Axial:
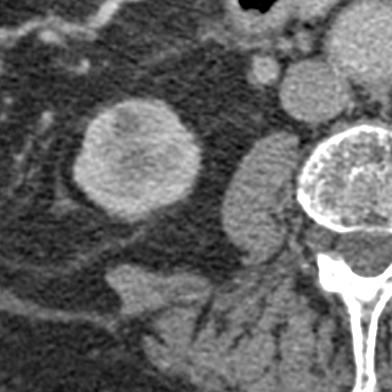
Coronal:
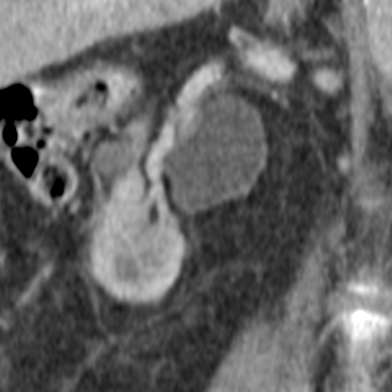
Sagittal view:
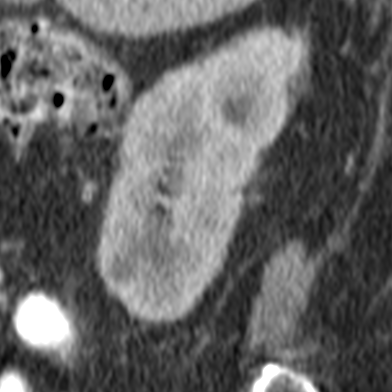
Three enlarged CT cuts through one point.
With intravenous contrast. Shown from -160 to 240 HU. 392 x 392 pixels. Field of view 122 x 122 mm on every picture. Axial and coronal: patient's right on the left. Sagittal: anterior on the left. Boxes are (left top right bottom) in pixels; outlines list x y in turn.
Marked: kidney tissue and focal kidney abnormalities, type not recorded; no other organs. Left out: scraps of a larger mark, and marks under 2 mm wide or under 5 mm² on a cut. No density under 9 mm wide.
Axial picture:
Right kidney tissue: outline (128 97 147 97 149 102 159 102 165 105 173 111 181 126 191 133 194 137 194 142 199 144 199 173 194 176 194 181 191 184 188 195 175 203 172 208 154 211 141 216 138 221 128 221 120 213 102 208 96 200 88 197 88 192 75 181 75 162 80 160 80 152 83 149 88 124 102 110 113 105 117 107 114 114 114 129 118 133 133 133 139 127 140 119 137 112 132 107 124 106), cut through its lower third.
Abnormality of the right kidney, anterior part, 9 x 9 mm, outline (118 107 133 107 137 111 140 118 140 125 139 128 134 133 117 133 114 130 114 113).
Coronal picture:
Right kidney (84 163 190 310).
- Abnormality of the right kidney, 17 x 13 mm, outline (123 137 127 139 126 144 133 156 132 169 121 173 117 177 111 177 102 181 92 180 89 175 89 162 90 153 94 147 101 142).
- Abnormality of the right kidney, lower third, 8 x 6 mm, outline (118 263 137 263 139 264 140 272 137 280 134 282 122 282 120 281 114 269).
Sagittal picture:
Right kidney tissue: outline (260 28 278 28 287 33 301 33 305 39 305 56 302 68 284 83 288 100 283 121 257 164 256 172 242 204 233 236 227 243 221 267 208 290 198 299 197 306 189 315 181 320 155 322 136 320 129 314 126 307 110 295 97 267 97 243 102 235 105 212 117 178 124 168 126 161 123 144 129 116 139 99 160 79 177 68 208 56 217 48 225 46 236 38 255 32).
- The right kidney has an abnormality of 8 x 6 mm, anterior lower third, outline (116 262 131 262 134 263 135 264 134 276 125 282 115 282 113 281 109 275 108 268 113 263).
- Right renal abnormality, at (108 145 128 174); seen only at its margin on this cut.
- 11 x 10 mm abnormality of the right kidney, posterior part, outline (231 94 249 94 252 96 254 104 254 112 251 117 246 121 245 124 241 127 234 126 221 111 221 104 227 96).
- Right renal abnormality, outline (302 69 307 69 310 71 311 75 310 92 308 94 300 96 293 96 288 94 285 90 284 81 291 78); only its edge is cut here.
Axial (112 105 142 135), coronal (112 261 142 284) and sagittal (106 260 137 284) show the same abnormality: right kidney, anterior lower third, 8 x 8 x 6 mm (transverse x AP x craniocaudal).